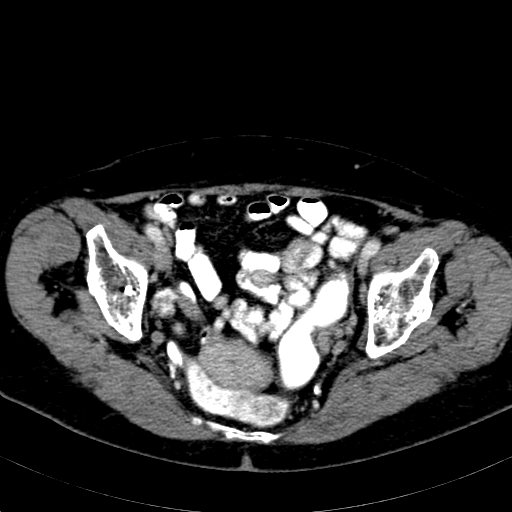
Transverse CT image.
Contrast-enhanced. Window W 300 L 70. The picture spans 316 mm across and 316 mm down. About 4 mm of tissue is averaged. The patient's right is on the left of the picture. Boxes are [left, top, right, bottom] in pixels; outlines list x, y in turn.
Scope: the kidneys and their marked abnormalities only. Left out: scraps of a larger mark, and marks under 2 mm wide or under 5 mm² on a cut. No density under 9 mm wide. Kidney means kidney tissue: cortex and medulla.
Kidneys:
The slice lies below the level of the kidneys, by roughly 14 cm; no kidney tissue is cut.